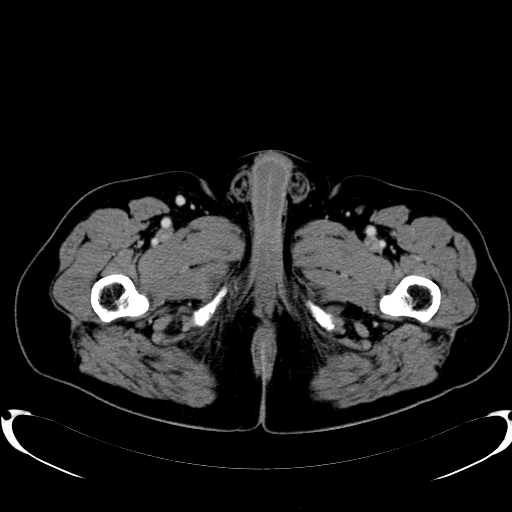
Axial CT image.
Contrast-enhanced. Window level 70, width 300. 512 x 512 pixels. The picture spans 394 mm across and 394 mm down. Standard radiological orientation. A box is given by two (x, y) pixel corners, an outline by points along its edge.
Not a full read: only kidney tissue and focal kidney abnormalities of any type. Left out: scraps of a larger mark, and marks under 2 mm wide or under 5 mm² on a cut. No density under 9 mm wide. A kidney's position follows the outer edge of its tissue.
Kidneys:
This slice is about 24 cm below the level of the kidneys and shows no kidney.